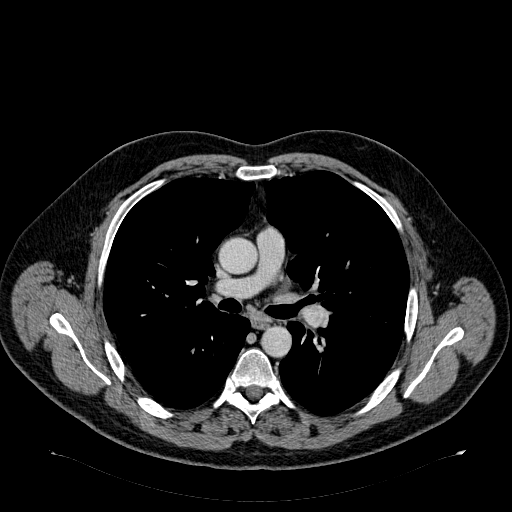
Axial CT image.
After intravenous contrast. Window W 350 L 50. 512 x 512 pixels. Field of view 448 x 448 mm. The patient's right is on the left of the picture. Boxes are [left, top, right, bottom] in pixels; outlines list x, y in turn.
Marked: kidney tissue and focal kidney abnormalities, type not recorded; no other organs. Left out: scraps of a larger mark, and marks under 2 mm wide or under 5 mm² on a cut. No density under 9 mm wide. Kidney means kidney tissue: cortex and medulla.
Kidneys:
This slice is about 16 cm above the level of the kidneys and shows no kidney.